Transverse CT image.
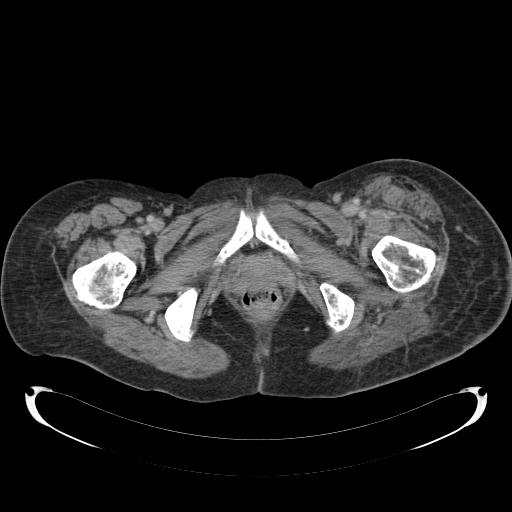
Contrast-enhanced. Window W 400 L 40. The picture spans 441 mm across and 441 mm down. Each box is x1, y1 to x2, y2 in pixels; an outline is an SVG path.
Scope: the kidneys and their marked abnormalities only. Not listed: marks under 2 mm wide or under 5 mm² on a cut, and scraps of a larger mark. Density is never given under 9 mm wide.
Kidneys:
No kidney is on this slice, which lies about 15 cm below the level of the kidneys.